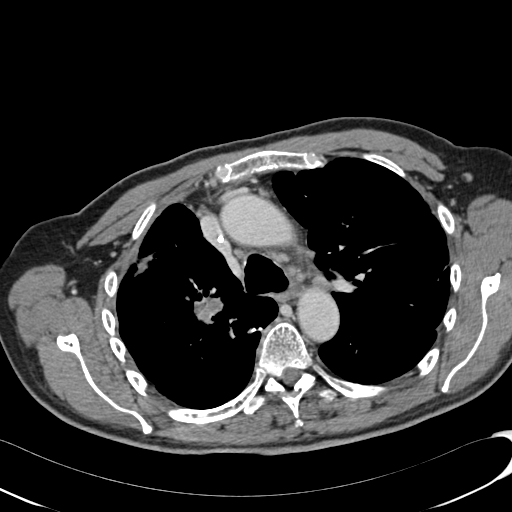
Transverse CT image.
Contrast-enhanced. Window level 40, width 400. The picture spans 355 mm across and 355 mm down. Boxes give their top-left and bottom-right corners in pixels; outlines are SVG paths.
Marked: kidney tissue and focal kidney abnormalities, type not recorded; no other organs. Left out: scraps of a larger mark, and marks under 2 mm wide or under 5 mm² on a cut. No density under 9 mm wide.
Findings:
The slice lies above the level of the kidneys, by roughly 18 cm; no kidney tissue is cut.